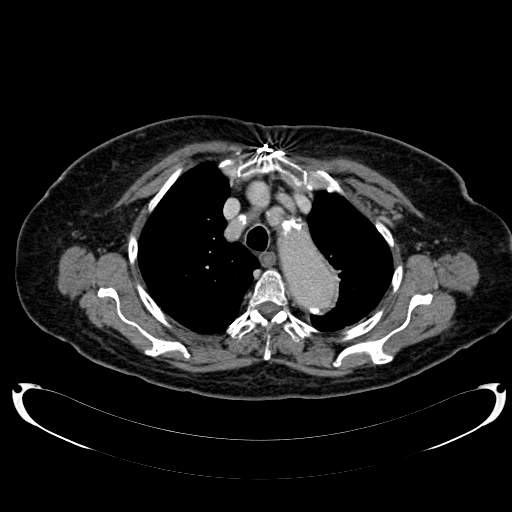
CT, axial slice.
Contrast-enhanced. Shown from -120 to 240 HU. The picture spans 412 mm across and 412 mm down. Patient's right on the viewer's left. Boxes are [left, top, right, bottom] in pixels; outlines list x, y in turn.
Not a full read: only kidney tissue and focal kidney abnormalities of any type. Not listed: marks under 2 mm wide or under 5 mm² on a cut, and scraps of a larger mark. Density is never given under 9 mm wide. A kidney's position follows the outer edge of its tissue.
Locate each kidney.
No kidney is on this slice, which lies about 21 cm above the level of the kidneys.
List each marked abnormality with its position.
None.